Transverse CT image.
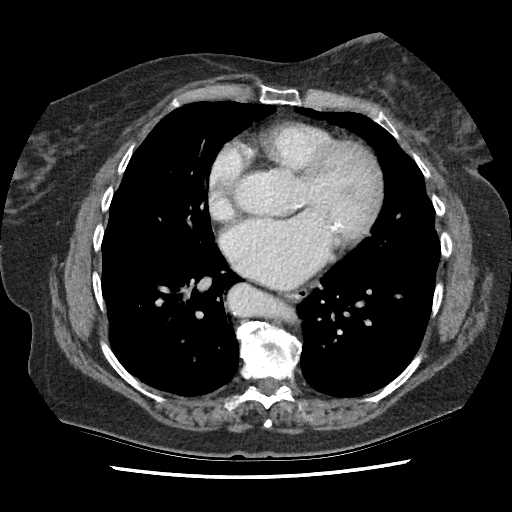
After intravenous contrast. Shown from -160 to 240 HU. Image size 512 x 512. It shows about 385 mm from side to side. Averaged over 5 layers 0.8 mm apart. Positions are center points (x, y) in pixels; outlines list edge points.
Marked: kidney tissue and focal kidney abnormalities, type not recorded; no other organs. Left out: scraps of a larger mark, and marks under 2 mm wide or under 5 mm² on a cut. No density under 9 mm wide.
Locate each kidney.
This slice is about 5 cm above the level of the kidneys and shows no kidney.
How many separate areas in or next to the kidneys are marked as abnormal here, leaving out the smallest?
None.